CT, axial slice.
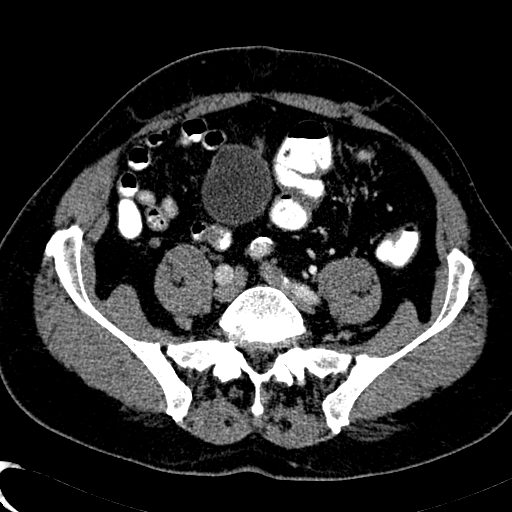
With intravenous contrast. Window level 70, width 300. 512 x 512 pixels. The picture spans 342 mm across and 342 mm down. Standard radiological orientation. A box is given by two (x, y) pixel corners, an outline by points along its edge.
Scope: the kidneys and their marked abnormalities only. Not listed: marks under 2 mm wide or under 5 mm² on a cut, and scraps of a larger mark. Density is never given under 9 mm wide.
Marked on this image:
This slice is about 4 cm below the level of the kidneys and shows no kidney.